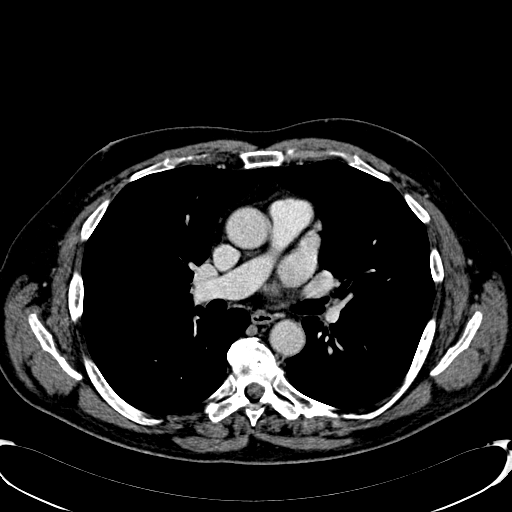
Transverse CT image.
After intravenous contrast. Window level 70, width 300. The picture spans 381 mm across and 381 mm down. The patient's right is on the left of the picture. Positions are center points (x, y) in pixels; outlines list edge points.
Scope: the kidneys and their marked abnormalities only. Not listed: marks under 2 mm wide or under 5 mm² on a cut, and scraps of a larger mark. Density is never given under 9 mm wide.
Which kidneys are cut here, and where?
No kidney is on this slice, which lies roughly 17 cm above the level of the kidneys.
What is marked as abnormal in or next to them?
None.